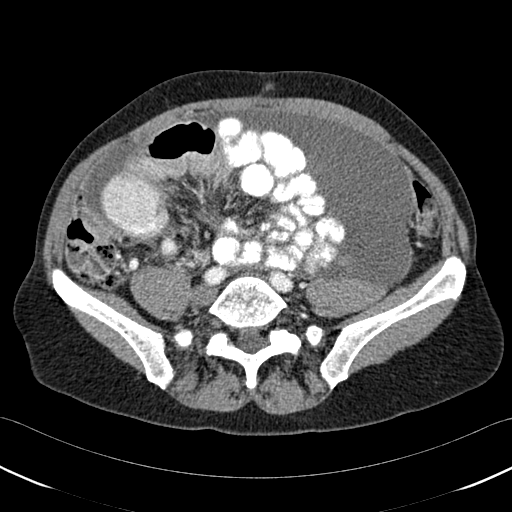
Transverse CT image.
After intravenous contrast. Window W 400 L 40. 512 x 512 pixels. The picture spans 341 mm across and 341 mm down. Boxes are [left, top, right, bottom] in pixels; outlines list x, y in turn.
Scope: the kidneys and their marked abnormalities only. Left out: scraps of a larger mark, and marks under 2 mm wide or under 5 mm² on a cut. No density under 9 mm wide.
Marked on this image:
This slice is about 6 cm below the level of the kidneys and shows no kidney.